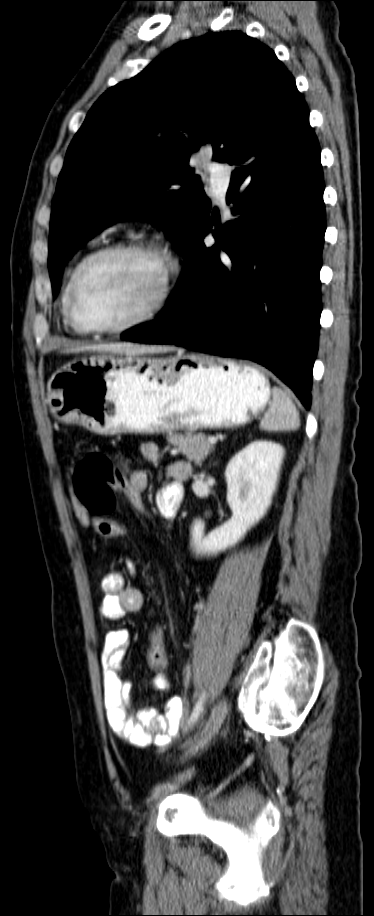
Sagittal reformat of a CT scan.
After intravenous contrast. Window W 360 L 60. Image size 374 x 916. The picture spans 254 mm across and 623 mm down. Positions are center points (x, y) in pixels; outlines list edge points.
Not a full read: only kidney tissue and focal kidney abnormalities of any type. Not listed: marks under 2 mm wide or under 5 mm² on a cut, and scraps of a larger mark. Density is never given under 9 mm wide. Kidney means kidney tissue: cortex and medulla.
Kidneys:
Left kidney tissue: outline (255, 440) (274, 440) (283, 449) (275, 484) (275, 489) (264, 515) (256, 525) (249, 528) (243, 536) (231, 546) (222, 548) (210, 554) (193, 553) (191, 551) (191, 534) (192, 525) (195, 521) (202, 521) (204, 533) (206, 535) (208, 535) (217, 526) (225, 523) (231, 517) (232, 511) (227, 502) (227, 483) (225, 478) (226, 468) (229, 462) (234, 458) (239, 451) (243, 450) (248, 444).
No abnormality is recorded in the left kidney on this cut.